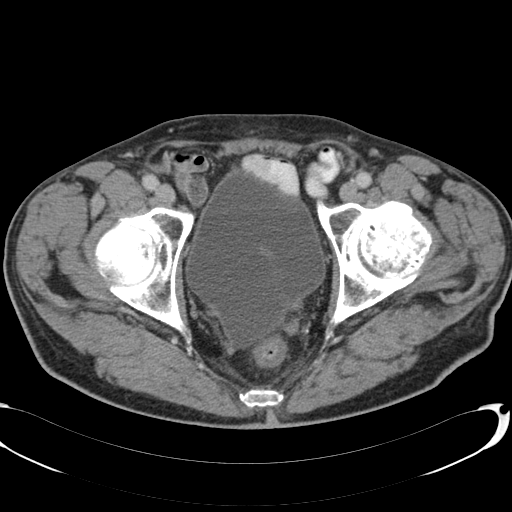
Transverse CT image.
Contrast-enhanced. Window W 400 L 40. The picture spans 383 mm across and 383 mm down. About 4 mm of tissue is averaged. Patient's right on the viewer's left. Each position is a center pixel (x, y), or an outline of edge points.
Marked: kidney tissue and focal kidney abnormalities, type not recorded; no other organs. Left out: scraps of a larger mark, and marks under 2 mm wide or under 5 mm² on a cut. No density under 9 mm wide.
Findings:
The slice lies below the level of the kidneys, by about 9 cm; no kidney tissue is cut.